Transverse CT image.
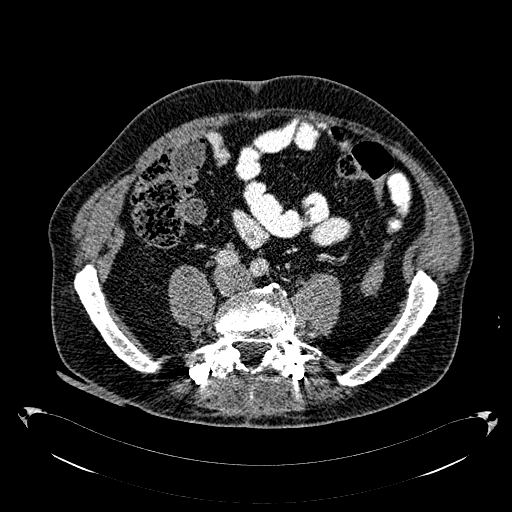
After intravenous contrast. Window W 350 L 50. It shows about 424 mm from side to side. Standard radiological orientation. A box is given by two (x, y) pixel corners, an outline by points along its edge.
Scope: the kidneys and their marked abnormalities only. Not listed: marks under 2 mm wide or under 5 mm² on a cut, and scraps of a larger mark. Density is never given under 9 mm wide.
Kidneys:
This slice is about 4 cm below the level of the kidney and shows no kidney.